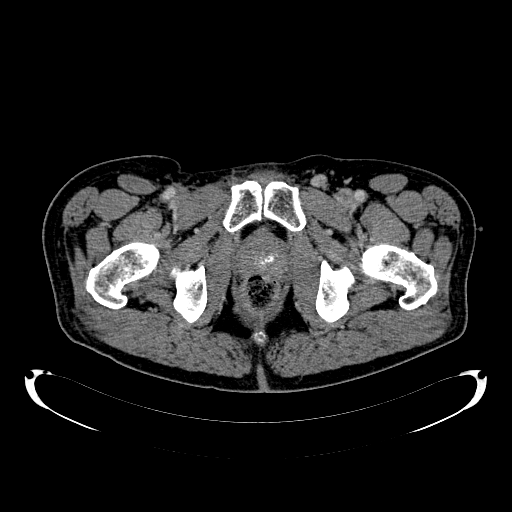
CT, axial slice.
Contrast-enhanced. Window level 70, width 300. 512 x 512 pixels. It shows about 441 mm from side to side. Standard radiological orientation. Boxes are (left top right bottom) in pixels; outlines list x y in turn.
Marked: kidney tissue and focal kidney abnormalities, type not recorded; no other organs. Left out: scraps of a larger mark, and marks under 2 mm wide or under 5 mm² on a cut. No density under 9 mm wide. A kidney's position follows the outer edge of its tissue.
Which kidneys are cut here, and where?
The slice lies below the level of the kidneys, by roughly 18 cm; no kidney tissue is cut.
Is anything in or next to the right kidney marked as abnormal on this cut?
No.
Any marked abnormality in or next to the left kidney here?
No.